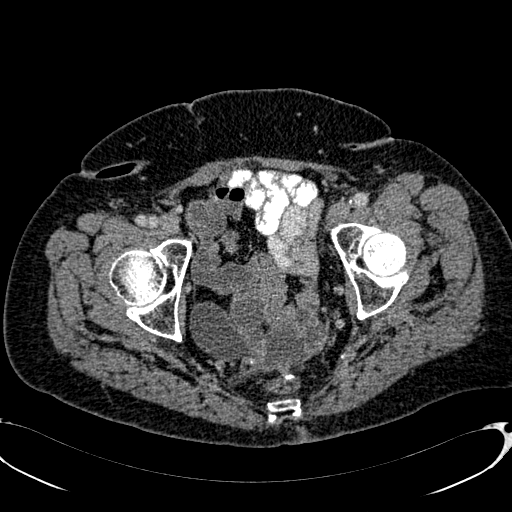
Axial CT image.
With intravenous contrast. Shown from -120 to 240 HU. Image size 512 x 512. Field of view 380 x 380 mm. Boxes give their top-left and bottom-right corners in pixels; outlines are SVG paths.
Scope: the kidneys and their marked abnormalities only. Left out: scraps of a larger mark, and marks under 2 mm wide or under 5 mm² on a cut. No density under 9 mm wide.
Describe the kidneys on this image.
This slice is roughly 11 cm below the level of the kidneys and shows no kidney.